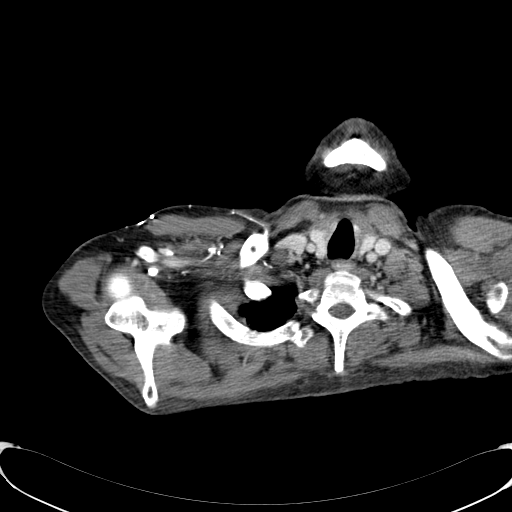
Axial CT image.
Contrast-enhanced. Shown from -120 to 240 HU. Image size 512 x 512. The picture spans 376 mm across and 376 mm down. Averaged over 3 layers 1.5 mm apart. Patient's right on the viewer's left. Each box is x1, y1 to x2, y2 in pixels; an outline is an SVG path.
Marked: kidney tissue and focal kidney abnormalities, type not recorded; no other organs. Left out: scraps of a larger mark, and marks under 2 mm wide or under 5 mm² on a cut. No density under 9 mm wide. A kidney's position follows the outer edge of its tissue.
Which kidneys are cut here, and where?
This slice is about 26 cm above the level of the kidneys and shows no kidney.
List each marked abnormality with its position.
None.